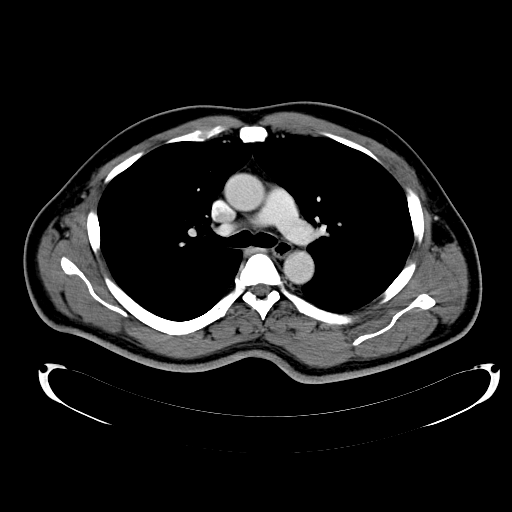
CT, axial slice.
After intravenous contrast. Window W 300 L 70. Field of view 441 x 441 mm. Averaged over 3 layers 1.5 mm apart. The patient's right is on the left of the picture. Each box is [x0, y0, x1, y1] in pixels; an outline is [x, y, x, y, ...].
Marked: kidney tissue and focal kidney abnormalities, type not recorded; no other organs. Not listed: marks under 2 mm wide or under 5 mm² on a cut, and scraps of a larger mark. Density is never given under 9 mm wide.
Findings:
No kidney is on this slice, which lies about 15 cm above the level of the kidneys.